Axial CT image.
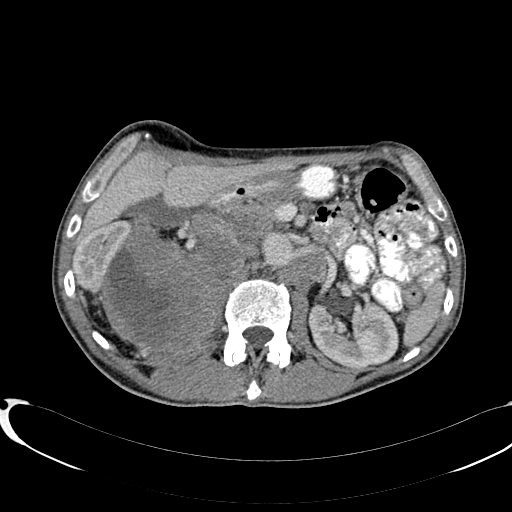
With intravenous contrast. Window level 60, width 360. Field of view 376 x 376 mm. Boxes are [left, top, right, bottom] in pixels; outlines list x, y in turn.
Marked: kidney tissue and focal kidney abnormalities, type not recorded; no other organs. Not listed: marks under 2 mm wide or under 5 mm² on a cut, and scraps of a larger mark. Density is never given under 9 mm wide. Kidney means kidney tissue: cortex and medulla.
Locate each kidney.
Right kidney tissue: outline [113, 222, 129, 222, 131, 223, 133, 229, 116, 259, 110, 265, 109, 272, 105, 278, 103, 287, 93, 293, 92, 291, 86, 289, 80, 284, 75, 269, 73, 267, 74, 254, 75, 255, 76, 251, 78, 250, 80, 238, 86, 236, 90, 231, 96, 230, 99, 227, 108, 225, 109, 223]. Left kidney tissue: outline [371, 304, 382, 309, 391, 317, 398, 331, 399, 345, 398, 349, 392, 358, 383, 364, 370, 366, 367, 369, 354, 369, 338, 364, 319, 350, 314, 342, 312, 331, 309, 325, 311, 310, 318, 305, 323, 306, 331, 314, 336, 331, 340, 334, 351, 338, 355, 330, 361, 330, 365, 327, 365, 307]; the slice crosses its mid portion.
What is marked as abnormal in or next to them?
No focal abnormality is marked in either kidney on this image.